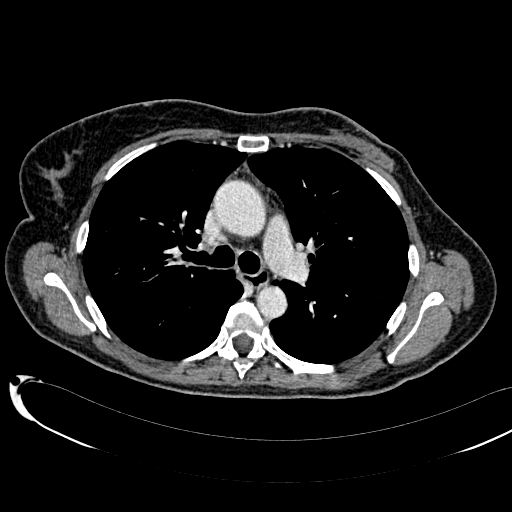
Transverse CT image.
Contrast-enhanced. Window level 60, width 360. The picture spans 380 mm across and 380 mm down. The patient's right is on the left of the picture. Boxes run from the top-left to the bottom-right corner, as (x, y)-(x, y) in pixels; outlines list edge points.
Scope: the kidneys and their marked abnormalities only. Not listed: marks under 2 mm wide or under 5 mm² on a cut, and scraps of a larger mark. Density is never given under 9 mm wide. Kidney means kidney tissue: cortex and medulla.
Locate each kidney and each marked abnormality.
This slice is roughly 16 cm above the level of the kidneys and shows no kidney.